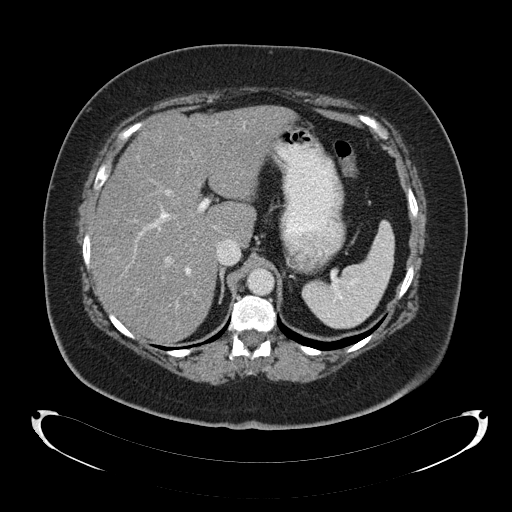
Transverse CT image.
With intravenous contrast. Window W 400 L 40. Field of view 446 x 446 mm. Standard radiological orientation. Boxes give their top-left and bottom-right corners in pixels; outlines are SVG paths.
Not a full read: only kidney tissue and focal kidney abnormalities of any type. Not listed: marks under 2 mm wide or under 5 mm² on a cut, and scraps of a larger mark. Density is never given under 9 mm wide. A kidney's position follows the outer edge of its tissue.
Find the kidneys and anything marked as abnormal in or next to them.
The slice lies above the level of the kidneys, by less than 3 cm; no kidney tissue is cut.